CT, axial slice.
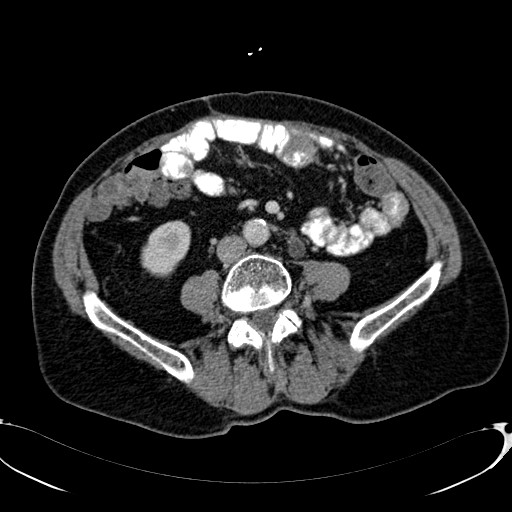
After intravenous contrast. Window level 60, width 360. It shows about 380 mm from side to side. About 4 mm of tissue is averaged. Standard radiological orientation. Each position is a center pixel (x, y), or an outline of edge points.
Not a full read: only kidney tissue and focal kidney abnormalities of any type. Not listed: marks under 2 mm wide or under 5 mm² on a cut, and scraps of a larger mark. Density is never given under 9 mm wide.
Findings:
Right kidney tissue: outline (181, 222) (188, 227) (191, 235) (191, 242) (187, 254) (171, 273) (157, 274) (149, 271) (142, 262) (142, 251) (146, 246) (149, 245) (152, 233) (165, 223). The left kidney is not seen on this cut.
No lesion is recorded in the right kidney on this cut.